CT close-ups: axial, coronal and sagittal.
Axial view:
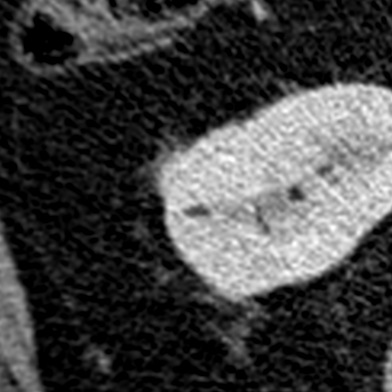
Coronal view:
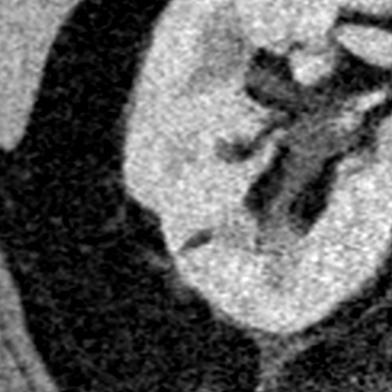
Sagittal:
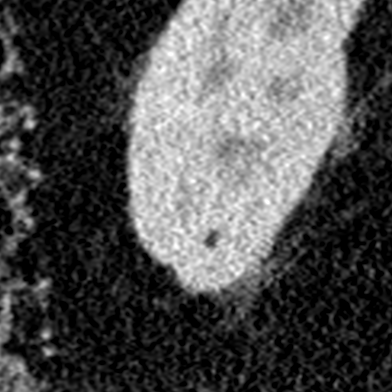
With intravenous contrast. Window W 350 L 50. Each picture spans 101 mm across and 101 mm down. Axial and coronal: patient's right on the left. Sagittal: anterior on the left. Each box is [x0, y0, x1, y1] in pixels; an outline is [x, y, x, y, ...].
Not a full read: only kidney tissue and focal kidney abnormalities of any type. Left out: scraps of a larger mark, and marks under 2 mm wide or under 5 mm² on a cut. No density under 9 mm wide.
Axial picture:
Right kidney [163, 80, 391, 299]; the slice crosses its lower third (partly outside the picture).
- The right kidney has an abnormality of 6 mm, lateral part, at [184, 204, 212, 219].
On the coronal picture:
Right kidney tissue: [119, 0, 391, 336] (partly outside the picture).
Abnormality of the right kidney, lateral lower third, 8 mm, at [182, 229, 213, 251].
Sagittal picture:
Right kidney [125, 0, 364, 292] (partly outside the picture).
Abnormality of the right kidney, at [203, 230, 220, 249]; under 5 mm on this cut.
The abnormality at [184, 204, 212, 219] (axial), [182, 229, 213, 251] (coronal) and [203, 230, 220, 249] (sagittal) is one and the same: right kidney, lateral lower third, 7 mm wide, 3 mm deep and 5 mm tall on these cuts.